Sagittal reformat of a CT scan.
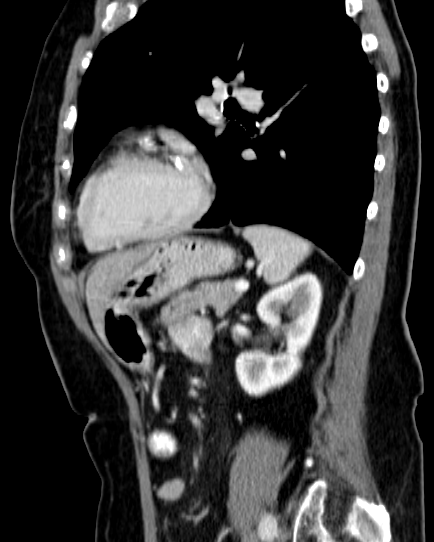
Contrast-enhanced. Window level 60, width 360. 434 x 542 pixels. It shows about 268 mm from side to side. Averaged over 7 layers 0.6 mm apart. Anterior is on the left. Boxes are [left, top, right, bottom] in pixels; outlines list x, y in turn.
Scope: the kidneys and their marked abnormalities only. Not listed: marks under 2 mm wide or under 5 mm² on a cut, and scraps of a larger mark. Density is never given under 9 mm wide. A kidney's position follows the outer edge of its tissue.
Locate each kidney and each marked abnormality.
The left renal parenchyma is at [233, 273, 324, 397].
The left kidney shows no marked lesion here.